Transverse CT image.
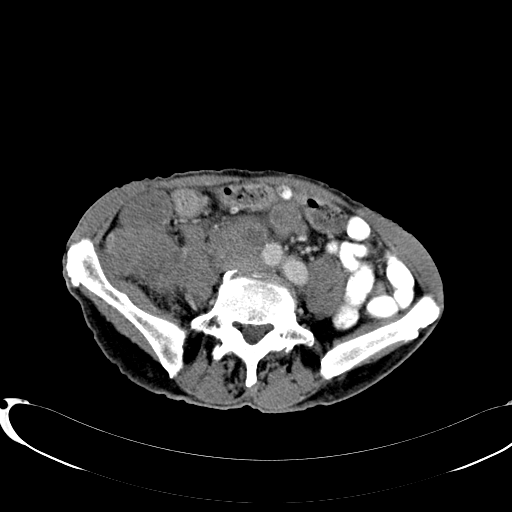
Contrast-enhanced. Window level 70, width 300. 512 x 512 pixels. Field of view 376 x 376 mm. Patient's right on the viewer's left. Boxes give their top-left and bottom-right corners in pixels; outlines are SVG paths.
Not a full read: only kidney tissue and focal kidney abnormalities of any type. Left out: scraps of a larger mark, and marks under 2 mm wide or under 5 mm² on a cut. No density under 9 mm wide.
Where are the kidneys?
No kidney is on this slice, which lies roughly 6 cm below the level of the kidneys.
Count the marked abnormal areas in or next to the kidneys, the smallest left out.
None.